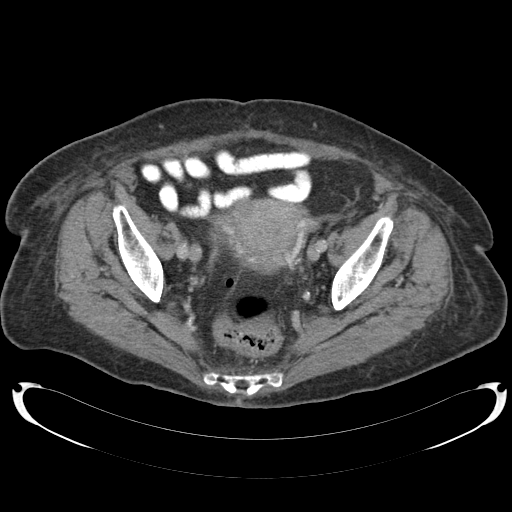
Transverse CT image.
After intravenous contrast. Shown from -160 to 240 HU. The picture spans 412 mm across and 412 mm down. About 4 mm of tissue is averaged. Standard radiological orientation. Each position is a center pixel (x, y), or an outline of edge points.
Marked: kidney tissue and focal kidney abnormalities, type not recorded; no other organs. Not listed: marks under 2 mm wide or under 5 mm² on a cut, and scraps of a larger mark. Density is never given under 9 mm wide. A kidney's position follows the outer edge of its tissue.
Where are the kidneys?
This slice is about 11 cm below the level of the kidneys and shows no kidney.
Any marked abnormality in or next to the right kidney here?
No.
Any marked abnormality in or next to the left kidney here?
No.